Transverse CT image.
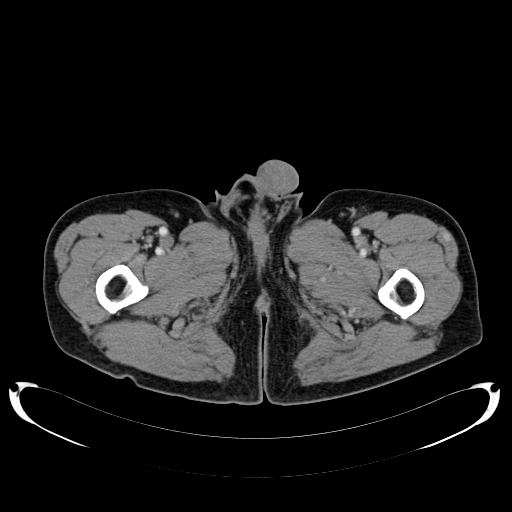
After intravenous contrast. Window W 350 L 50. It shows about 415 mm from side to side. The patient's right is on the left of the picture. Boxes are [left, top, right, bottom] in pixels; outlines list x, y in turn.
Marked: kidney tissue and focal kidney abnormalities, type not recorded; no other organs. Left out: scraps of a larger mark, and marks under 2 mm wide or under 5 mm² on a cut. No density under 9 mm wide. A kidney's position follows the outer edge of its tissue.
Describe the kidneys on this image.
This slice is about 26 cm below the level of the kidneys and shows no kidney.